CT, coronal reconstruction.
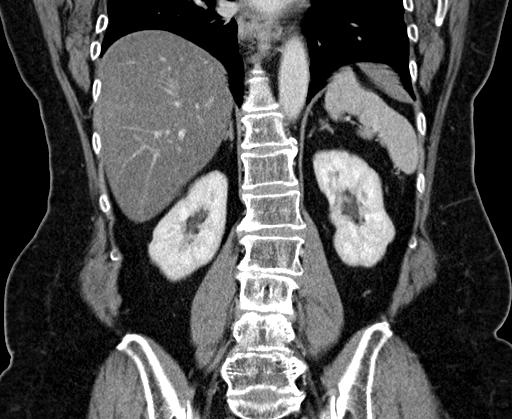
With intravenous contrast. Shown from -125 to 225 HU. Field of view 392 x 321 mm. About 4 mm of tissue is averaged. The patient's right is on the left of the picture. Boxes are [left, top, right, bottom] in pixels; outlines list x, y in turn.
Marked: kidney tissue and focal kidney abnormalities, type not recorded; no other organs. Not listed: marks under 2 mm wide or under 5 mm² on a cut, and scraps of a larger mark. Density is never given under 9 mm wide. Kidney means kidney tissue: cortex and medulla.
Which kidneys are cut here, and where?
Right kidney tissue: outline [213, 171, 221, 172, 228, 182, 226, 218, 220, 243, 210, 261, 200, 266, 192, 273, 181, 279, 172, 279, 162, 270, 149, 254, 148, 249, 153, 239, 153, 232, 163, 218, 191, 189, 193, 185, 198, 180]. Left kidney tissue: outline [329, 151, 344, 151, 351, 156, 355, 156, 361, 159, 374, 170, 381, 181, 383, 205, 389, 218, 394, 225, 395, 236, 388, 244, 384, 255, 376, 263, 372, 265, 362, 266, 347, 263, 339, 254, 335, 246, 335, 226, 332, 220, 331, 208, 327, 197, 318, 185, 313, 164, 314, 158, 318, 154].
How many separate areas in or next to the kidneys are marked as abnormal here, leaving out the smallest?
None.
No focal abnormality is recorded in either kidney on this cut.